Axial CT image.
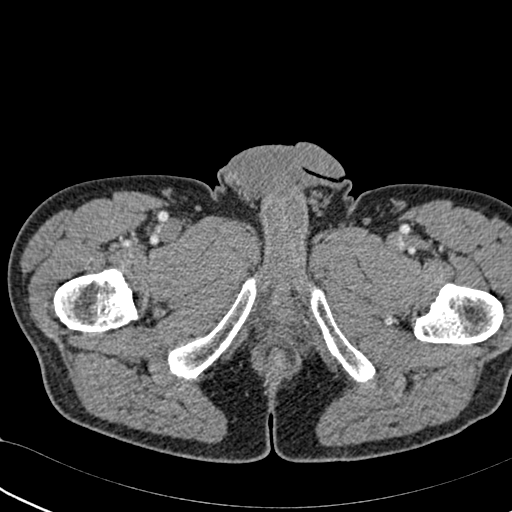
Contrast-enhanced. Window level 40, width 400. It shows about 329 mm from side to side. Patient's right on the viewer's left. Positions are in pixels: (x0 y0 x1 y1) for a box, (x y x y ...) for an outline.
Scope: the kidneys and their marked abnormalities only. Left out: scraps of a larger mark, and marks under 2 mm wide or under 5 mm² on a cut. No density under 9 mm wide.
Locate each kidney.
The slice lies below the level of the kidney, by about 24 cm; no kidney tissue is cut.
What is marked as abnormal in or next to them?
None.